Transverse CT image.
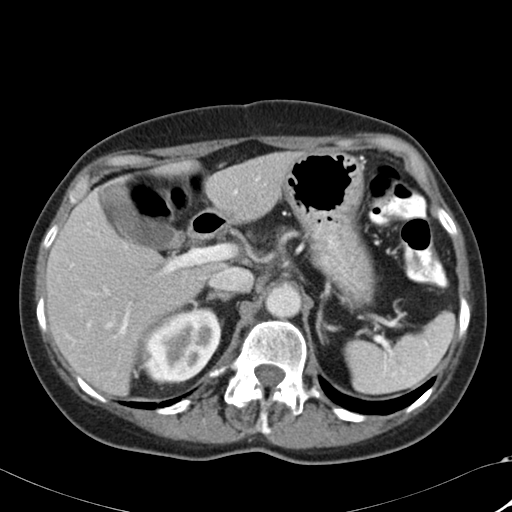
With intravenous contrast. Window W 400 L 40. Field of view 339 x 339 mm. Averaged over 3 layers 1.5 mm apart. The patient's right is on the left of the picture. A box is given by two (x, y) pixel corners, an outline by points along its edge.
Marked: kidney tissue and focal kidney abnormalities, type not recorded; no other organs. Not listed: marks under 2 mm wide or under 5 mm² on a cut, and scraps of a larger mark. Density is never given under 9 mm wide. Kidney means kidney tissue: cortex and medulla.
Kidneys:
The right renal parenchyma is at (142, 306)-(222, 384), cut through its upper pole. No left kidney on this image.
- 8 x 5 mm focal lesion of the right kidney, lateral part, at (143, 349)-(153, 363).